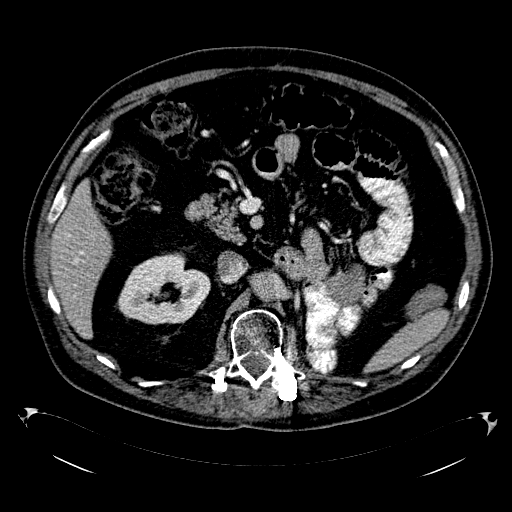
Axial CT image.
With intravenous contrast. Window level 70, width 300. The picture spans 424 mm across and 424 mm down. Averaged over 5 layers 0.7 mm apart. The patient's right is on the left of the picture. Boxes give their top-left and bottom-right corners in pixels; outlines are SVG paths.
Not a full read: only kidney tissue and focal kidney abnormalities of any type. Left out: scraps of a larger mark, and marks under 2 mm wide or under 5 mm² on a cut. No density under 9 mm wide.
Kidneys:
Right kidney tissue: outline M162 255H177L182 257L183 270L185 272L197 271L204 274L210 281V292L207 294L205 299L194 314L190 318L182 322L151 324L136 318H129L128 315L120 311L119 307V298L129 277L141 264L150 259Z. There is no left kidney.
No abnormality is recorded in the right kidney on this cut.